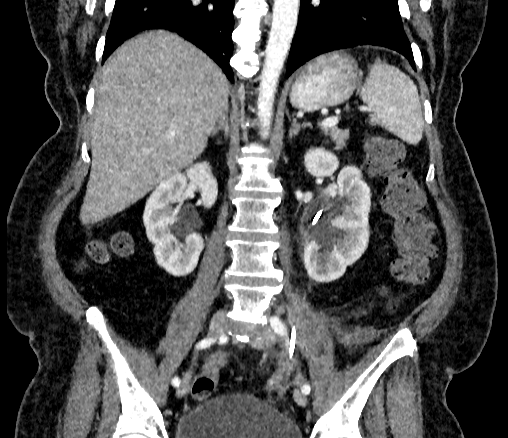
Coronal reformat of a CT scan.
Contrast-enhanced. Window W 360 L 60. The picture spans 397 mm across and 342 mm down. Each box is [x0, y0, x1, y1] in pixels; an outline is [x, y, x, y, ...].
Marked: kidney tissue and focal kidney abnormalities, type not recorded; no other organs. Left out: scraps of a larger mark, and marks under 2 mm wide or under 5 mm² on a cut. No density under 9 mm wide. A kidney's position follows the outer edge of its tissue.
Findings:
The right renal parenchyma is at [141, 161, 220, 279]. Left kidney tissue: in two parts, outline [347, 165, 353, 165, 360, 170, 362, 177, 370, 188, 371, 206, 369, 213, 369, 241, 367, 243, 364, 254, 361, 256, 360, 259, 349, 266, 341, 277, 332, 282, 317, 283, 308, 276, 306, 268, 303, 264, 303, 255, 305, 253, 304, 247, 307, 244, 325, 244, 332, 239, 336, 239, 340, 236, 342, 233, 335, 224, 335, 218, 343, 207, 344, 202, 341, 200, 339, 195, 337, 178, 340, 170] and outline [310, 149, 325, 149, 333, 153, 338, 159, 338, 168, 335, 172, 328, 177, 320, 177, 319, 178, 312, 177, 307, 172, 305, 167, 305, 155, 307, 151].
No focal abnormality is marked in either kidney on this image.